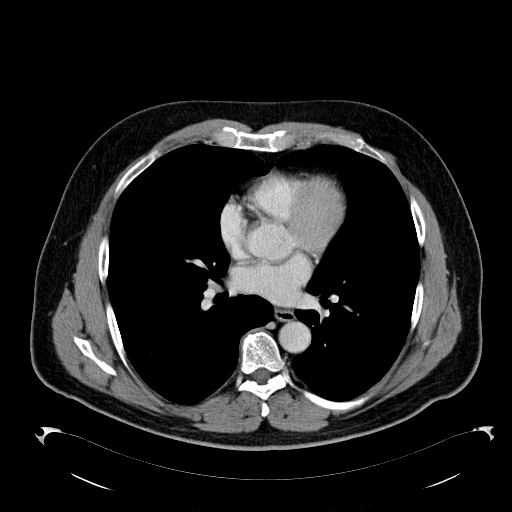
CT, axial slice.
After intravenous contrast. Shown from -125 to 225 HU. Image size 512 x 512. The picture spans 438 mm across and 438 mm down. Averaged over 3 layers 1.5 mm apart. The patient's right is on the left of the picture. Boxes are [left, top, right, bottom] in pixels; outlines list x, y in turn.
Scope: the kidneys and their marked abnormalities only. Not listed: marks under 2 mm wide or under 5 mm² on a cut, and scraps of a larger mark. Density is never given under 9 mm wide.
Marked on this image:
The slice lies above the level of the kidneys, by about 13 cm; no kidney tissue is cut.